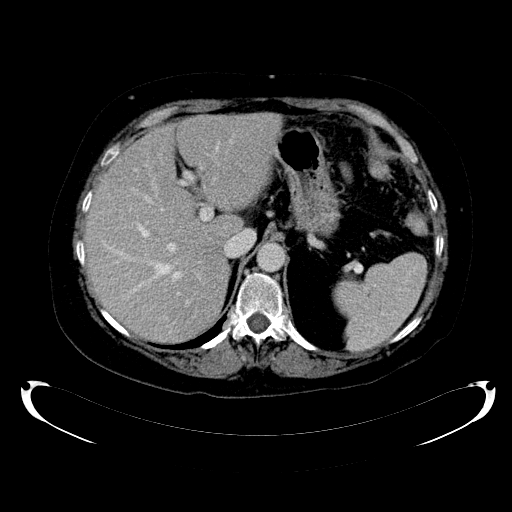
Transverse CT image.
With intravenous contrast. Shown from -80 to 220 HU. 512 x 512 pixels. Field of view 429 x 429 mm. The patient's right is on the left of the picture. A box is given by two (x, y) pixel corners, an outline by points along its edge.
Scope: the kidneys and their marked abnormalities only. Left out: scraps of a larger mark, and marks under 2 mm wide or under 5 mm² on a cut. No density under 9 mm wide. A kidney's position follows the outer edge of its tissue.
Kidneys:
No kidney is on this slice, which lies less than 3 cm above the level of the kidney.